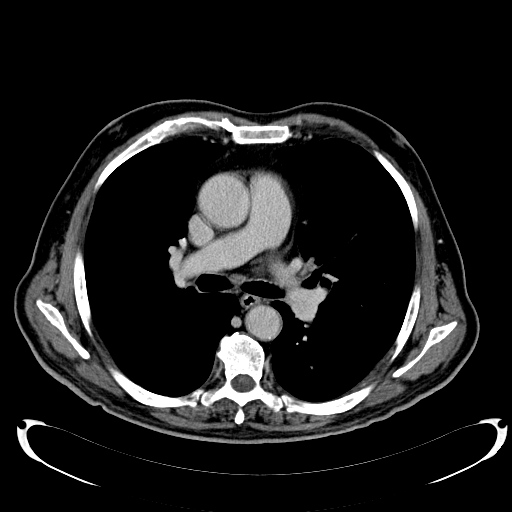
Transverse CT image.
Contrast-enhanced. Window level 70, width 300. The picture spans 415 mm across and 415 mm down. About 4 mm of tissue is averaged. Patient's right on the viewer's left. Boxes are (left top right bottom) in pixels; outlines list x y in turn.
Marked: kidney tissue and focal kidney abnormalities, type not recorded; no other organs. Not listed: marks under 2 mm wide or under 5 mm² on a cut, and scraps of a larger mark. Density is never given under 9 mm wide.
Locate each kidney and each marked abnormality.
This slice is roughly 19 cm above the level of the kidneys and shows no kidney.